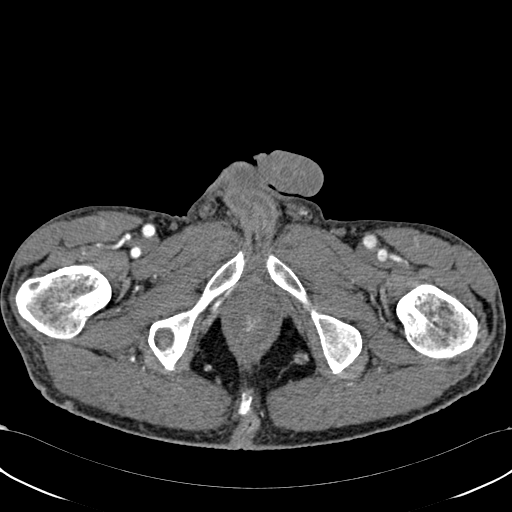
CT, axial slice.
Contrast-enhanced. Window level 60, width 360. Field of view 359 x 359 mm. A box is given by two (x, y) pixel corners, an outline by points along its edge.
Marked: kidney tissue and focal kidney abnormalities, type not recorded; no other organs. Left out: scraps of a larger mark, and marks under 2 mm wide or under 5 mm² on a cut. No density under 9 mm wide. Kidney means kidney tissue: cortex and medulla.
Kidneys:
The slice lies below the level of the kidney, by roughly 20 cm; no kidney tissue is cut.